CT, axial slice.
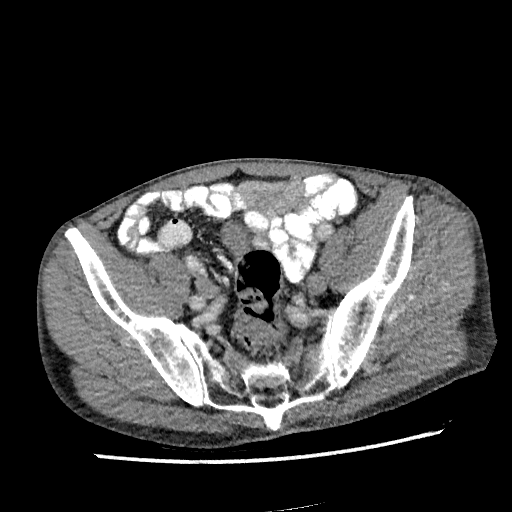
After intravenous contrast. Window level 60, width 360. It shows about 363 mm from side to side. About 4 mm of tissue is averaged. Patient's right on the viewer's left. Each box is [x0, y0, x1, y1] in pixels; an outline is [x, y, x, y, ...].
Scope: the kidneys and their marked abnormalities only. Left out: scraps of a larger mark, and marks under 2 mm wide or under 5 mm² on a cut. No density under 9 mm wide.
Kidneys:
No kidney is on this slice, which lies roughly 8 cm below the level of the kidneys.